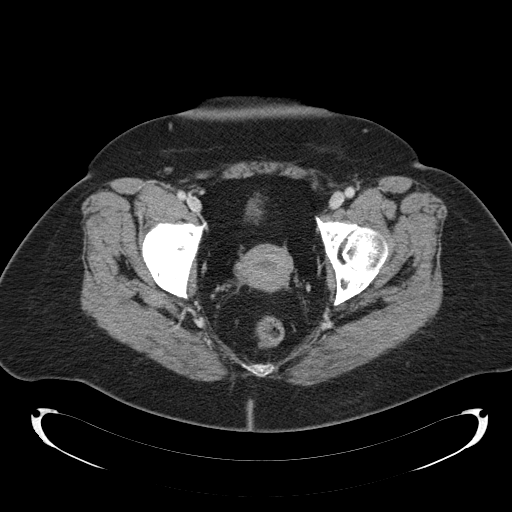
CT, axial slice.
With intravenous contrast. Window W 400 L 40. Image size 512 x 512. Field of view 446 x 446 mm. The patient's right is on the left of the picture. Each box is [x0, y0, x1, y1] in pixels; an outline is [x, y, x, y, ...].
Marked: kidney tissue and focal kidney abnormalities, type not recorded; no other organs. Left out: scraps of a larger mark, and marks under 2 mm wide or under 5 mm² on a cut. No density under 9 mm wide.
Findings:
The slice lies below the level of the kidneys, by about 14 cm; no kidney tissue is cut.